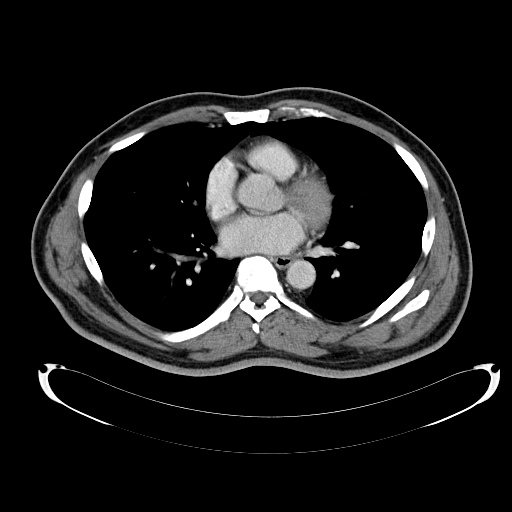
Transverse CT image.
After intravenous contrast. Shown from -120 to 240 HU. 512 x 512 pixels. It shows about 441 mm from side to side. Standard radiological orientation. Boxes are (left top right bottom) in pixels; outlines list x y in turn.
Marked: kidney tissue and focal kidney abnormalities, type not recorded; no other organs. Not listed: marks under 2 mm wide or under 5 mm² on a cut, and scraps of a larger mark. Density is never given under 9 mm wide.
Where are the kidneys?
The slice lies above the level of the kidneys, by roughly 10 cm; no kidney tissue is cut.
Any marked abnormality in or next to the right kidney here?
No.
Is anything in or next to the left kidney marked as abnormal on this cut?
No.